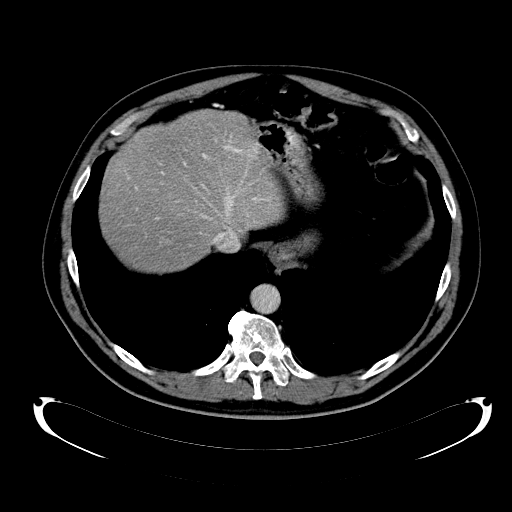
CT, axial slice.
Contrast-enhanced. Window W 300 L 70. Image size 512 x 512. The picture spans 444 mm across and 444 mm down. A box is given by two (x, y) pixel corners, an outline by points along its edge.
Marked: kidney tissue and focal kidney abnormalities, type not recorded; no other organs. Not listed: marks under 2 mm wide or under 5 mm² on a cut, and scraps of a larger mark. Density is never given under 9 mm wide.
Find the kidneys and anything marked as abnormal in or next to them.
The slice lies above the level of the kidneys, by roughly 6 cm; no kidney tissue is cut.